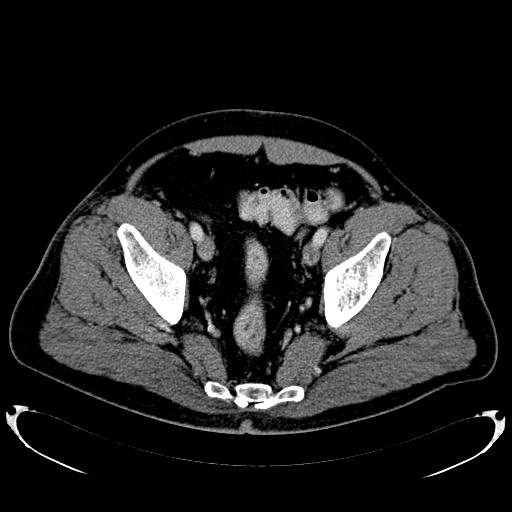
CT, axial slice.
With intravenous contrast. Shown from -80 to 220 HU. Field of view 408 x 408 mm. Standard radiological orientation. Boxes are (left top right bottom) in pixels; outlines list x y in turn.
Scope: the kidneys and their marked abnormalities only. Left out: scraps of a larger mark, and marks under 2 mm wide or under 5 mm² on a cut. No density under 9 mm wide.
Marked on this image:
The slice lies below the level of the kidneys, by roughly 10 cm; no kidney tissue is cut.